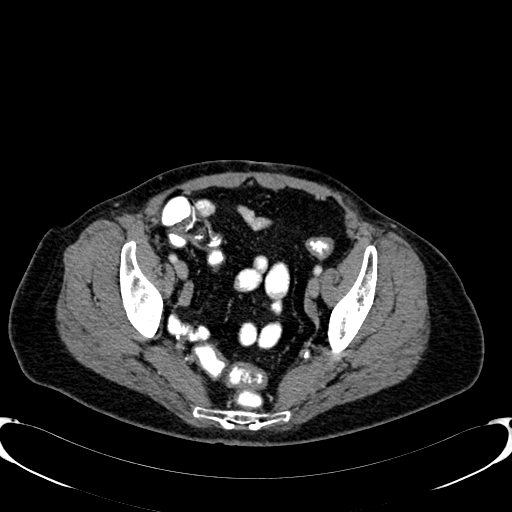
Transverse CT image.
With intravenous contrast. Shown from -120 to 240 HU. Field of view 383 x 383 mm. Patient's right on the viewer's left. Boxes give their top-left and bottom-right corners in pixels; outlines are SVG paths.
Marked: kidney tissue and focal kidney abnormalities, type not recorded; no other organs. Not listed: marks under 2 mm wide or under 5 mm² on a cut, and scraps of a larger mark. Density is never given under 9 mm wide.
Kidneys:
This slice is roughly 11 cm below the level of the kidneys and shows no kidney.